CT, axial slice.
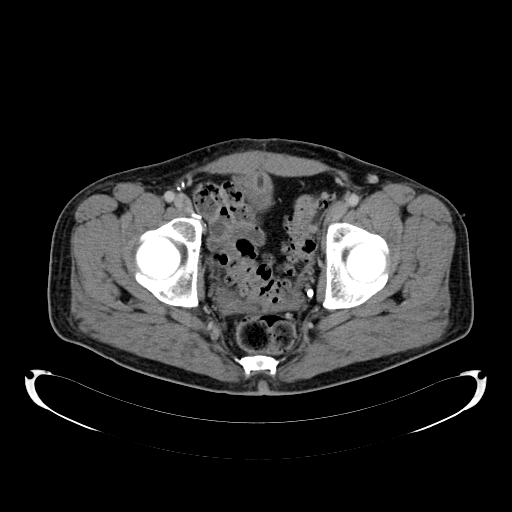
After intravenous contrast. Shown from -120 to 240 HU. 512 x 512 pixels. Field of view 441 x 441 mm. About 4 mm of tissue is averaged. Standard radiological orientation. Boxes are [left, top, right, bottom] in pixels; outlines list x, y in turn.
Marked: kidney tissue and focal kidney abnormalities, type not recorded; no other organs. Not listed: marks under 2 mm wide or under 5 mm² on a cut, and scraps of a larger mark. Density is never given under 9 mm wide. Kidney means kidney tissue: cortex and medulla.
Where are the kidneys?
No kidney is on this slice, which lies roughly 13 cm below the level of the kidneys.
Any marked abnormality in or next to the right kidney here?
No.
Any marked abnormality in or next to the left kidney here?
No.